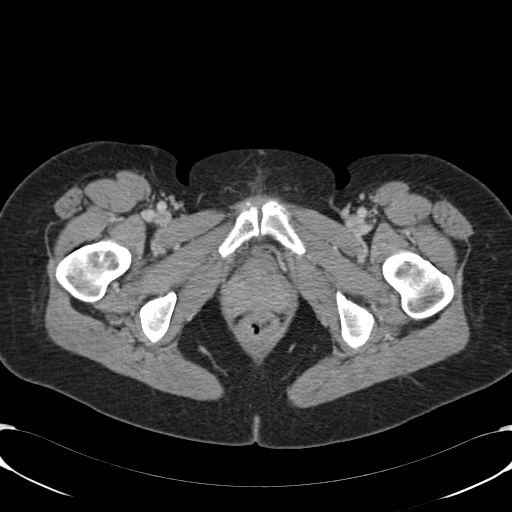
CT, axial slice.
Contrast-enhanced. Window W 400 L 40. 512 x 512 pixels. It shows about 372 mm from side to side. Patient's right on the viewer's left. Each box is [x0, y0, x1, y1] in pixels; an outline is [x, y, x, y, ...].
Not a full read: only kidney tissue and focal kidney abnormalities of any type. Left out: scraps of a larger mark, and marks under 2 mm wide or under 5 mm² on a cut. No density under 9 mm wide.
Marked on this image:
This slice is about 18 cm below the level of the kidneys and shows no kidney.